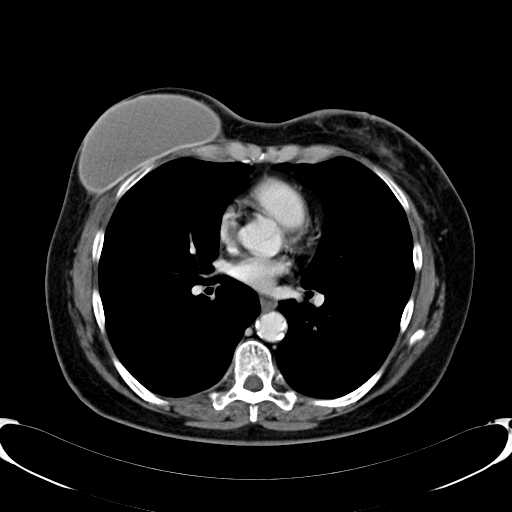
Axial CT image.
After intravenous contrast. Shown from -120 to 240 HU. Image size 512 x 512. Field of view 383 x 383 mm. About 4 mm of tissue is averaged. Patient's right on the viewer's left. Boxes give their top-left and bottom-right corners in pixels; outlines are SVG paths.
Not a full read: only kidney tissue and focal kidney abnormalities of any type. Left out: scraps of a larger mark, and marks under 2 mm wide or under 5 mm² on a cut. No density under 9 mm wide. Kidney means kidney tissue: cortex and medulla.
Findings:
No kidney is on this slice, which lies roughly 12 cm above the level of the kidneys.